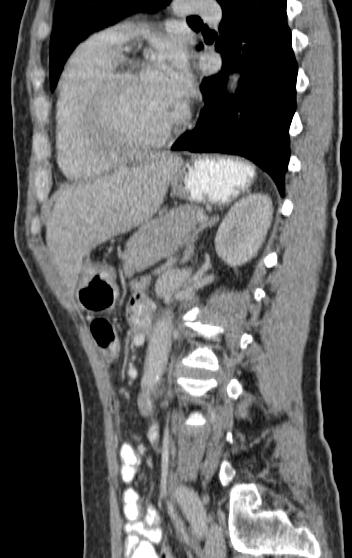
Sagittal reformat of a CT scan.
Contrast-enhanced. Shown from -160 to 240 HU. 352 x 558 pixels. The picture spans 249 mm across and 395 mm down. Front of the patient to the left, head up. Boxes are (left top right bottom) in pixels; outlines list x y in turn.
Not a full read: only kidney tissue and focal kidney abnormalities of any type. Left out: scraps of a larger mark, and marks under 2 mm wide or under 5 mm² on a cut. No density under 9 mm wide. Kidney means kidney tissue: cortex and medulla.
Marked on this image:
Left kidney (213 191 273 269).
The left kidney shows no marked lesion here.